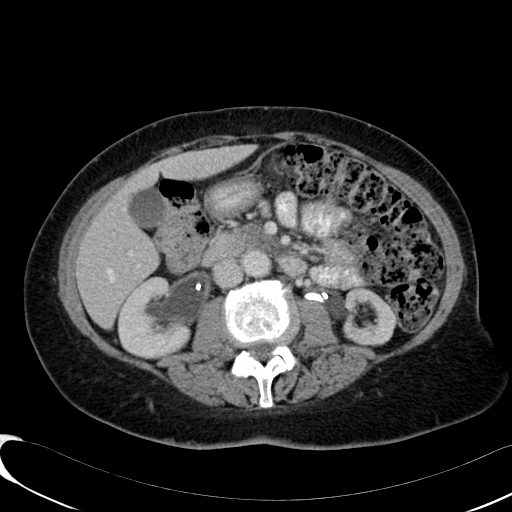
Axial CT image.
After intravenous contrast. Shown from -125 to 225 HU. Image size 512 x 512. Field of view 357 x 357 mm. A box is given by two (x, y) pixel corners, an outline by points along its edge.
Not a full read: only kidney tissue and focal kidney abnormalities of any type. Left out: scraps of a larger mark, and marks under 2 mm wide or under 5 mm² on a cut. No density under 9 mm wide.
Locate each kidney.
Right kidney tissue: (116, 275)-(191, 361); the slice crosses its mid portion. Left kidney tissue: (342, 286)-(399, 348).
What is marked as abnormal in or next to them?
No lesion is recorded in either kidney on this cut.